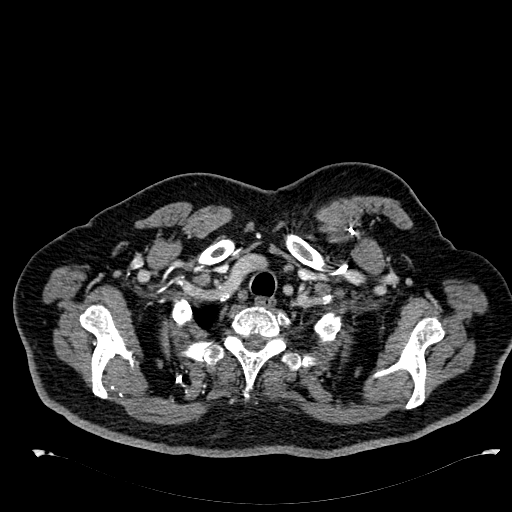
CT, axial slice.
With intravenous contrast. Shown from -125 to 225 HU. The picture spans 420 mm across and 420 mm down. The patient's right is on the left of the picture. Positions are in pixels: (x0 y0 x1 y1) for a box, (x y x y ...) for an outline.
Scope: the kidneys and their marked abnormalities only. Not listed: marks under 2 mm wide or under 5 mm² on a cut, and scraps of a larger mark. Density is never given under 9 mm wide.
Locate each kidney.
No kidney is on this slice, which lies about 25 cm above the level of the kidneys.
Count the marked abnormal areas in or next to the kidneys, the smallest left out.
None.